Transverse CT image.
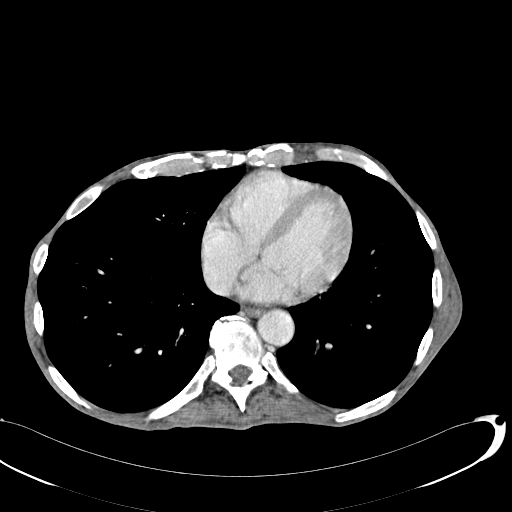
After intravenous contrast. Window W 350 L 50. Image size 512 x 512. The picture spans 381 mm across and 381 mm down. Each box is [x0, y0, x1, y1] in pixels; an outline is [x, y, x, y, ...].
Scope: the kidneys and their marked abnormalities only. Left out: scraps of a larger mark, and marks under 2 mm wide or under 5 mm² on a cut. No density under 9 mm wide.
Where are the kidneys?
No kidney is on this slice, which lies about 13 cm above the level of the kidney.
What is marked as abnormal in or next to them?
None.